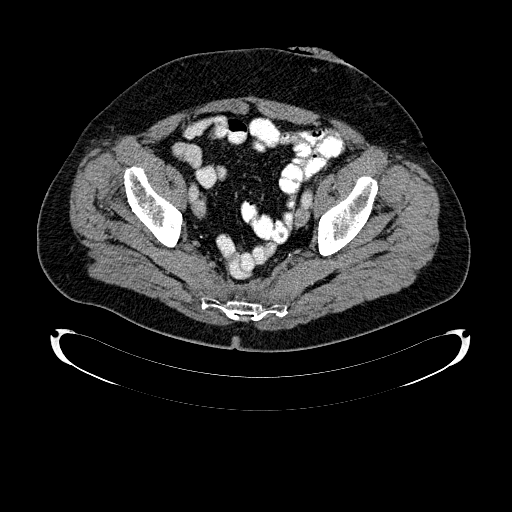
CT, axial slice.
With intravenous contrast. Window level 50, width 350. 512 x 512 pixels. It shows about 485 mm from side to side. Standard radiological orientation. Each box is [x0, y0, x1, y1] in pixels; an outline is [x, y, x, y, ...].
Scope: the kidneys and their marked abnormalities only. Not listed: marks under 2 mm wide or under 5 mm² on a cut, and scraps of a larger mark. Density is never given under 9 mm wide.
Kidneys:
This slice is about 11 cm below the level of the kidneys and shows no kidney.